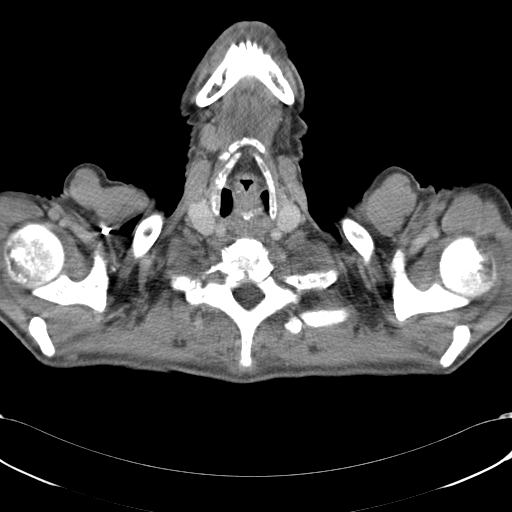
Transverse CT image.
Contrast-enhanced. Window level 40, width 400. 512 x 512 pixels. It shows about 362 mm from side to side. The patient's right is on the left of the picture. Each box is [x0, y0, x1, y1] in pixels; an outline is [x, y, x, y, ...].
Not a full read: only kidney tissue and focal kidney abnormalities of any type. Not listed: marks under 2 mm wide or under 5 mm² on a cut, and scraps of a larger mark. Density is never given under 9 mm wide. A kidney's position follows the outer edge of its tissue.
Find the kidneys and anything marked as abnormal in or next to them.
No kidney is on this slice, which lies roughly 30 cm above the level of the kidneys.